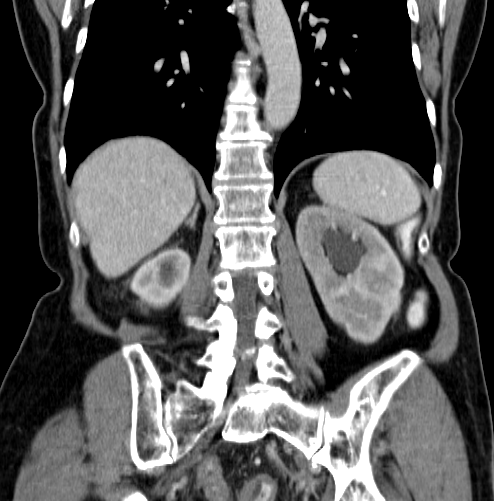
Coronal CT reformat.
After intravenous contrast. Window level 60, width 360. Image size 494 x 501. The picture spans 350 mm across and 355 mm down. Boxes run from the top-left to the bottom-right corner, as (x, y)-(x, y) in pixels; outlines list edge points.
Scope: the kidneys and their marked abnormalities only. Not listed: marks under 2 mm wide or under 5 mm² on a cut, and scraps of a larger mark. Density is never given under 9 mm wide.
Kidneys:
Right kidney (130, 244)-(192, 310). The left renal parenchyma is at (293, 203)-(406, 346).
No lesion is recorded in either kidney on this cut.